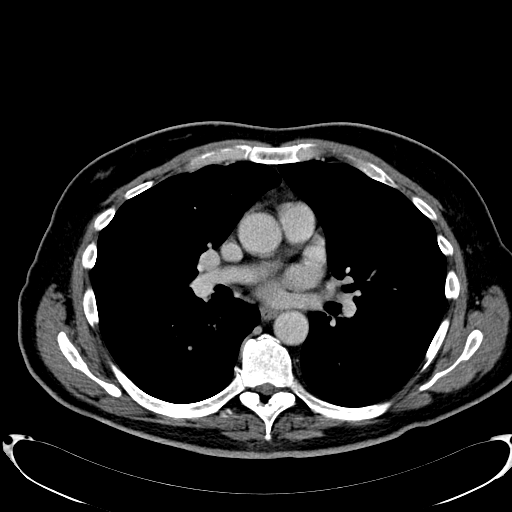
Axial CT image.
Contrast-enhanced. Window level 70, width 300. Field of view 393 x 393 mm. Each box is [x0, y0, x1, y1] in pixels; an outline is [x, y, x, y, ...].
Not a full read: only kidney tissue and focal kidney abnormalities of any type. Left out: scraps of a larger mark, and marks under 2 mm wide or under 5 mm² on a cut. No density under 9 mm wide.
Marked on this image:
No kidney is on this slice, which lies about 16 cm above the level of the kidneys.